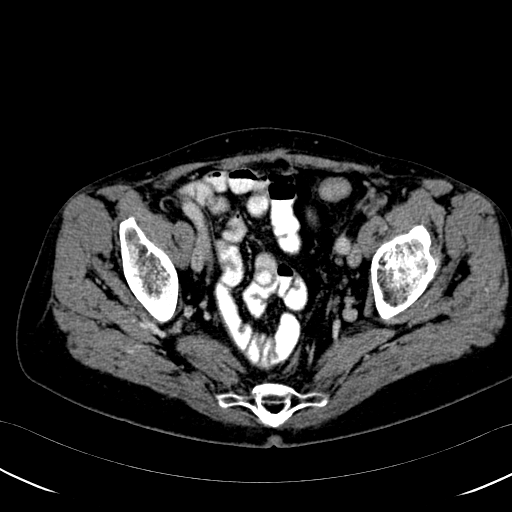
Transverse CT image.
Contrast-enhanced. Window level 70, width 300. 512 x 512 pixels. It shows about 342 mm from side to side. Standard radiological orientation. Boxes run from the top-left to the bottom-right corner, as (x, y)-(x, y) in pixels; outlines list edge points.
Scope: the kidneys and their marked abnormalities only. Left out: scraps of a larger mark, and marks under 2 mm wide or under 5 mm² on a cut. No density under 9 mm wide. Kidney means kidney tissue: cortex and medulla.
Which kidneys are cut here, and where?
The slice lies below the level of the kidneys, by about 10 cm; no kidney tissue is cut.
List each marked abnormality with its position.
None.